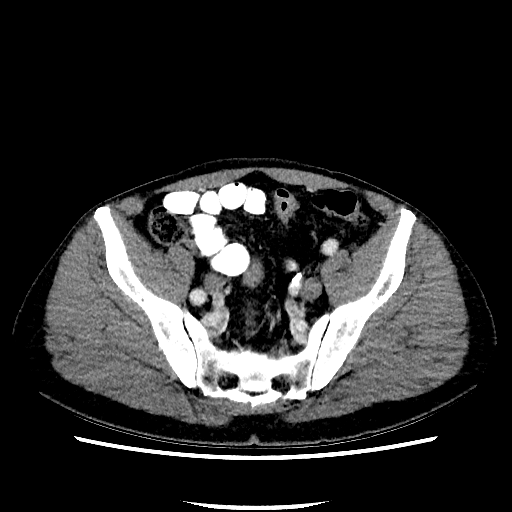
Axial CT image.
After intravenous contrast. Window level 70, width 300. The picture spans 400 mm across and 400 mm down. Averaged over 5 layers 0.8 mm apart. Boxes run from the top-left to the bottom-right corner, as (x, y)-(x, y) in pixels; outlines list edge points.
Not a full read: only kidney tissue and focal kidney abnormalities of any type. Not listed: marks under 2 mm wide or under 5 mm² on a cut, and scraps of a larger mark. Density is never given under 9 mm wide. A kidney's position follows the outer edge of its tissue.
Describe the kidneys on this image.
The slice lies below the level of the kidneys, by about 12 cm; no kidney tissue is cut.